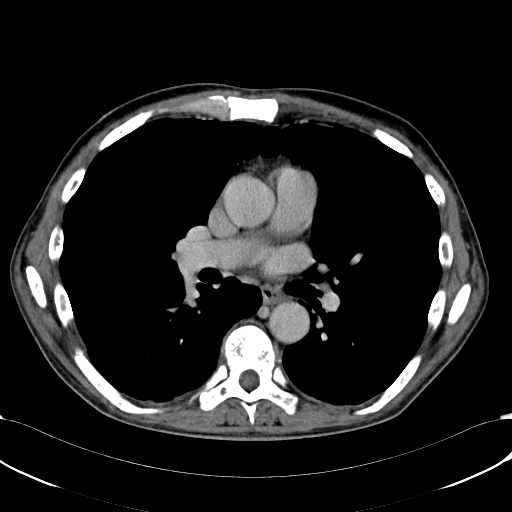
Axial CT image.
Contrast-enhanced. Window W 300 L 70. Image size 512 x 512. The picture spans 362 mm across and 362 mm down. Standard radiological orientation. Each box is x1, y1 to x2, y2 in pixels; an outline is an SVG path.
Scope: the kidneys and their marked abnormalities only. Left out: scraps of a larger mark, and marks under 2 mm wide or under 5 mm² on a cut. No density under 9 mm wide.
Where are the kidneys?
The slice lies above the level of the kidneys, by about 14 cm; no kidney tissue is cut.
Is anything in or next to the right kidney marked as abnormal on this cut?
No.
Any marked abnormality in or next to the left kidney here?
No.